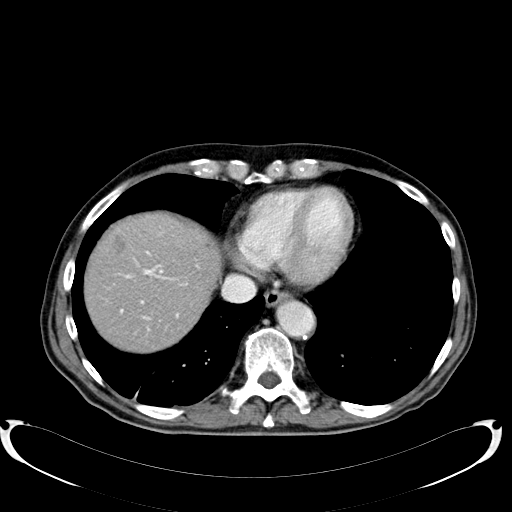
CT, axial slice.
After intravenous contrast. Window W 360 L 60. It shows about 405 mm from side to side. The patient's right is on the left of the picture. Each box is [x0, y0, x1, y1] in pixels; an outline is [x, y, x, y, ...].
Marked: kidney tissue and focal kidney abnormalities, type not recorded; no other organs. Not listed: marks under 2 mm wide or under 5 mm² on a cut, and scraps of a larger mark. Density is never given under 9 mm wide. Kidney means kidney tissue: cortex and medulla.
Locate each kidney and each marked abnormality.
No kidney is on this slice, which lies roughly 8 cm above the level of the kidney.